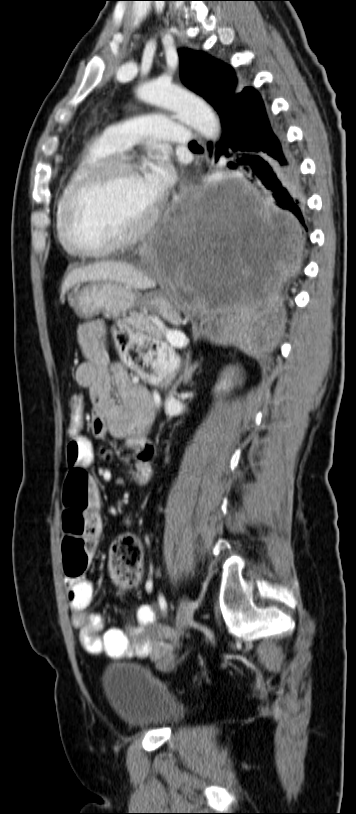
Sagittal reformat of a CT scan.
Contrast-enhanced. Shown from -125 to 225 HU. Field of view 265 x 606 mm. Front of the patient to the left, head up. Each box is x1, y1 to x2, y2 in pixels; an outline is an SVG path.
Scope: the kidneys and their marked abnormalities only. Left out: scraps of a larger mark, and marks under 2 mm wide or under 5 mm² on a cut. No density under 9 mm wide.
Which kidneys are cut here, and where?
The left renal parenchyma is at x1=216 y1=367 x2=239 y2=393.
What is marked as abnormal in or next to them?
The left kidney shows no marked focal abnormality here.